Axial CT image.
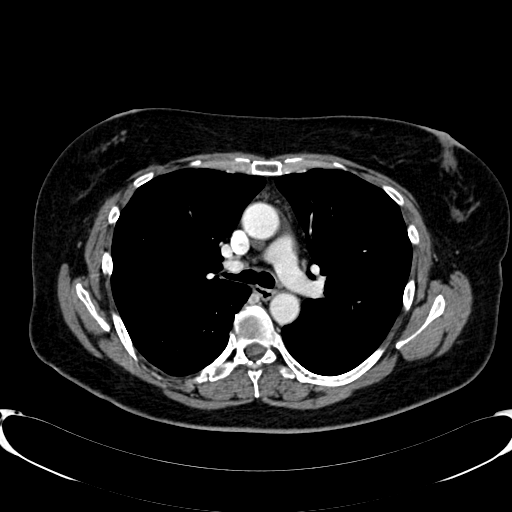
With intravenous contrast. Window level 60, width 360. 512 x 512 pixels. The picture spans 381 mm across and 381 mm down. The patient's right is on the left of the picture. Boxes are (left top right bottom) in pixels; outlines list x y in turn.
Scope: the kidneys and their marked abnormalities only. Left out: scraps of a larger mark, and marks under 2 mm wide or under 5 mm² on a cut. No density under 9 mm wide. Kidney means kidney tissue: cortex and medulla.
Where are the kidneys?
No kidney is on this slice, which lies about 17 cm above the level of the kidneys.
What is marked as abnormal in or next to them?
None.